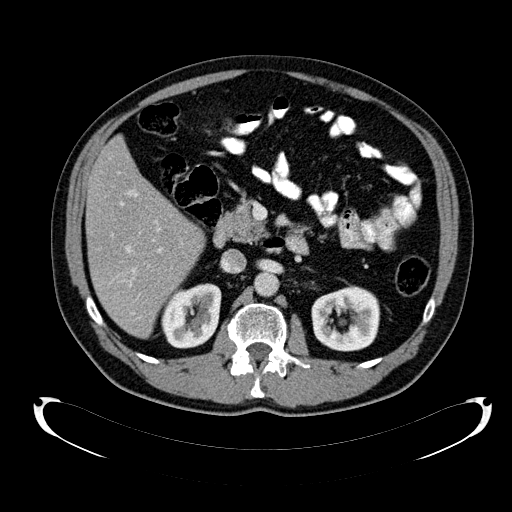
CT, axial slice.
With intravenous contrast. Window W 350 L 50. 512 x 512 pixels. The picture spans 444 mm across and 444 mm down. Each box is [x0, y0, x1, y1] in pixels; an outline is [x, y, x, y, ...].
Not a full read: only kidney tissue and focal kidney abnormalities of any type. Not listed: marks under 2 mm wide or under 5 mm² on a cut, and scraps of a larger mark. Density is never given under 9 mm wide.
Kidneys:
The right renal parenchyma is at [159, 282, 223, 350], at the level of its upper pole. The left renal parenchyma is at [310, 285, 381, 353].
No focal abnormality is marked in either kidney on this image.